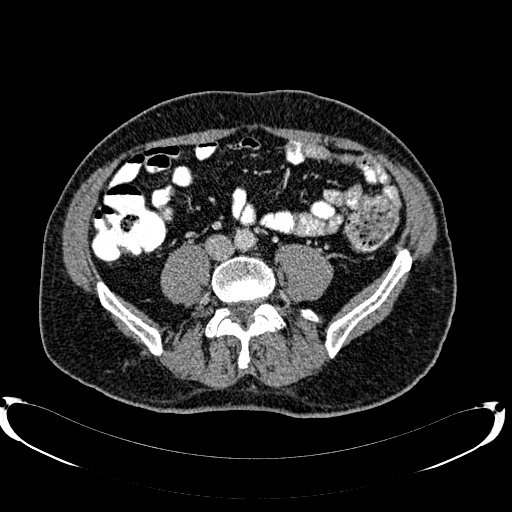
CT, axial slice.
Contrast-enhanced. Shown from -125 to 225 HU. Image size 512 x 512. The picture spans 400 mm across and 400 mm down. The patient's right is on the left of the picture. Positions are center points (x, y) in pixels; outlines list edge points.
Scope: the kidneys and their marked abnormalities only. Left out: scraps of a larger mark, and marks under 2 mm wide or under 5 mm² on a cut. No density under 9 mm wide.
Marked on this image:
The slice lies below the level of the kidneys, by about 3 cm; no kidney tissue is cut.